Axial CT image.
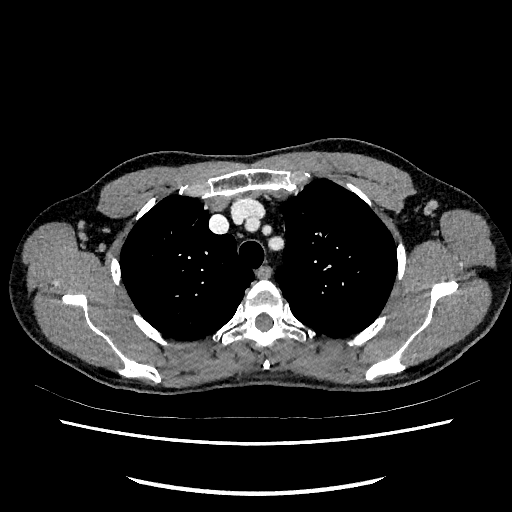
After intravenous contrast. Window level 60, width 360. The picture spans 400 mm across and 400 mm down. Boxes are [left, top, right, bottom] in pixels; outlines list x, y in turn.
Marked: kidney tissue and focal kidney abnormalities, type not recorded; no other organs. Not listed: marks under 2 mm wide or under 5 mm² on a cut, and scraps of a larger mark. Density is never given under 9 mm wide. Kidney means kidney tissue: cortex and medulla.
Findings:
No kidney is on this slice, which lies about 23 cm above the level of the kidneys.